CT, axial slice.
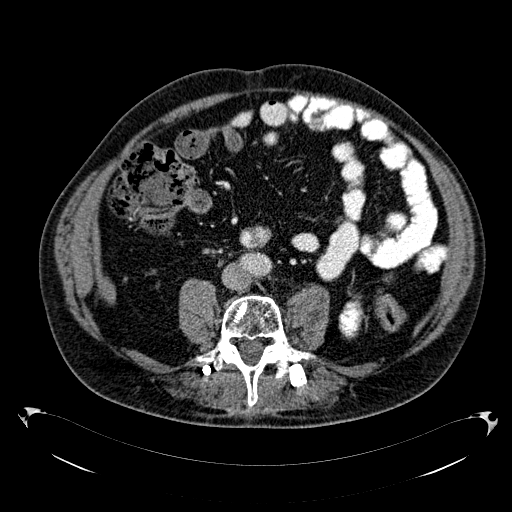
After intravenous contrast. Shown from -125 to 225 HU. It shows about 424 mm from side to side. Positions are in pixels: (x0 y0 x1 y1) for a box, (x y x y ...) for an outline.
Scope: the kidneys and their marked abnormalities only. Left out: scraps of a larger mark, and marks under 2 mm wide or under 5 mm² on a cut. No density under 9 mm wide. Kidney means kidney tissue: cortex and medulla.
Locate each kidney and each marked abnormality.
This slice is less than 3 cm below the level of the kidney and shows no kidney.